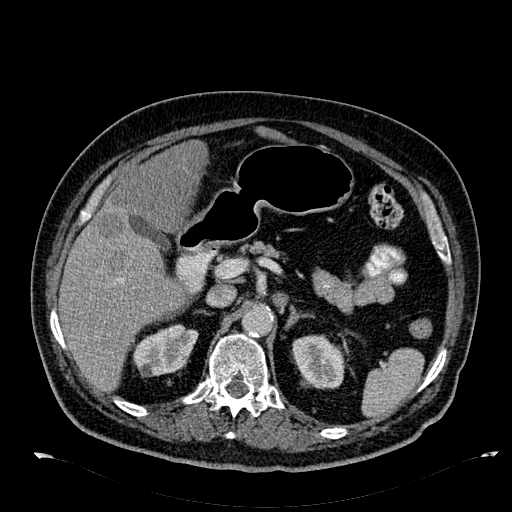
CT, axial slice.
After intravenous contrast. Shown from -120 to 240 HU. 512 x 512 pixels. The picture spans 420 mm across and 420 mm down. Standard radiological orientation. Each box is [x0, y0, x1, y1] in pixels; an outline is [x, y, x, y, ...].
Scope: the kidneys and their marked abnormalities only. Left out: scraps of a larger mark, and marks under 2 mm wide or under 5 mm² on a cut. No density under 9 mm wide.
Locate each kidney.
Right kidney tissue: outline [176, 325, 181, 325, 187, 329, 193, 329, 198, 333, 195, 345, 184, 366, 178, 369, 177, 371, 167, 372, 154, 376, 153, 368, 148, 364, 144, 365, 139, 371, 134, 363, 136, 348, 147, 337, 155, 335, 160, 331]; the slice crosses its upper pole. Left kidney tissue: outline [312, 335, 323, 336, 331, 344, 338, 347, 341, 351, 341, 354, 343, 355, 344, 378, 343, 382, 336, 388, 316, 388, 315, 386, 308, 384, 307, 381, 302, 377, 300, 370, 297, 367, 293, 351, 294, 341, 297, 339, 304, 338, 305, 336]; the slice crosses its upper pole.
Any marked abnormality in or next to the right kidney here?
Yes. The right kidney has a focal abnormality of 12 mm, posterolateral part, at [139, 363, 154, 379]; attenuation near 15 HU, close to water in density, darker than the nearby kidney tissue (about 105 HU).
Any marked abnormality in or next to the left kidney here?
None to list on this cut.